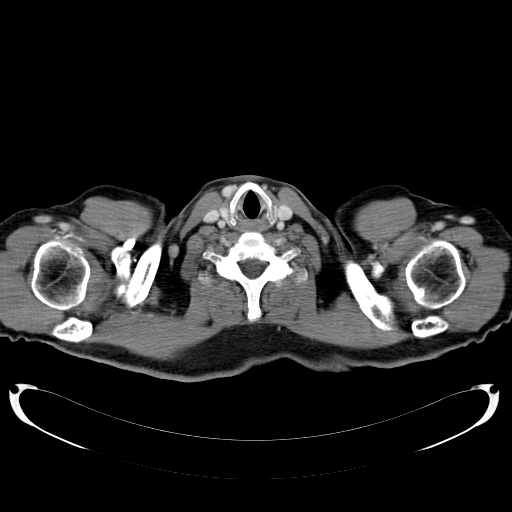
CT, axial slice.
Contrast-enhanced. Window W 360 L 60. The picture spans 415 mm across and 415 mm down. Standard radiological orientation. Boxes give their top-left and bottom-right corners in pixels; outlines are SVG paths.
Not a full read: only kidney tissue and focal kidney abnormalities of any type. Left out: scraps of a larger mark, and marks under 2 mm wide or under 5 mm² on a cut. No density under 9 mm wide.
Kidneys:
This slice is about 27 cm above the level of the kidneys and shows no kidney.